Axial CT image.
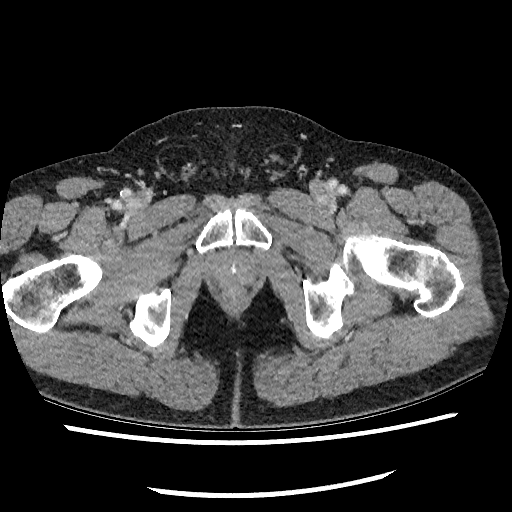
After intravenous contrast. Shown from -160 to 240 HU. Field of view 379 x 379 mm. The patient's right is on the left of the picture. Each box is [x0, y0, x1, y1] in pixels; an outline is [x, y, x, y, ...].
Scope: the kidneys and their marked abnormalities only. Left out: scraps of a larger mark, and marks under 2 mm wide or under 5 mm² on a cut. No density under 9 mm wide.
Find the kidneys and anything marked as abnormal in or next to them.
No kidney is on this slice, which lies roughly 21 cm below the level of the kidneys.